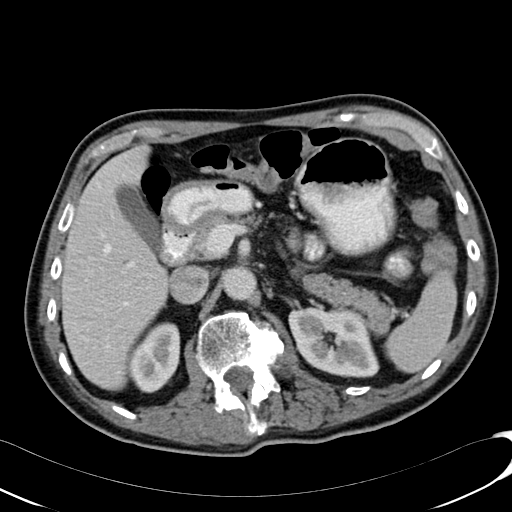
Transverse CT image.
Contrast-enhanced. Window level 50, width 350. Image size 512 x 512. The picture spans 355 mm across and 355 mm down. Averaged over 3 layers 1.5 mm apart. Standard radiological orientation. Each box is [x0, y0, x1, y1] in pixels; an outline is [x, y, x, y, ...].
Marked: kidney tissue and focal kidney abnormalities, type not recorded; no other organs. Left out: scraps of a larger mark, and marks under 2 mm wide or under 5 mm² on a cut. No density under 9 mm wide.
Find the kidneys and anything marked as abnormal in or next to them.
Right kidney [129, 324, 182, 394]; the slice crosses its upper pole. Left kidney tissue: [287, 308, 380, 378].
No lesion is recorded in either kidney on this cut.